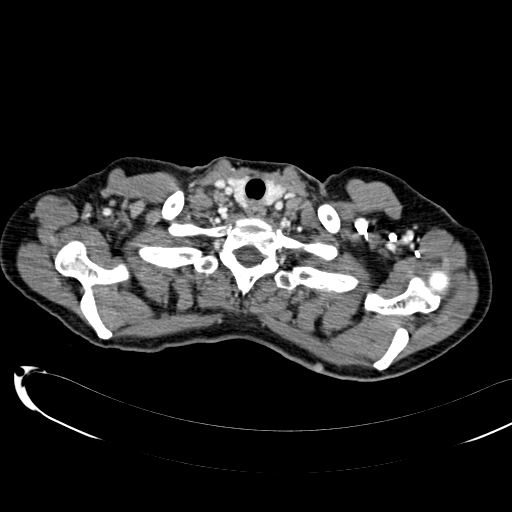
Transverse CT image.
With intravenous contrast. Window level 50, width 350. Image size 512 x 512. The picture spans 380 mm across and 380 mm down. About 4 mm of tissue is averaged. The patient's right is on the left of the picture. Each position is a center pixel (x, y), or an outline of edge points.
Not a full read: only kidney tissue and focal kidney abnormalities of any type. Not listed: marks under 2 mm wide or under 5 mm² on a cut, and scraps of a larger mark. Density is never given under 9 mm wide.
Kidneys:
This slice is roughly 24 cm above the level of the kidneys and shows no kidney.